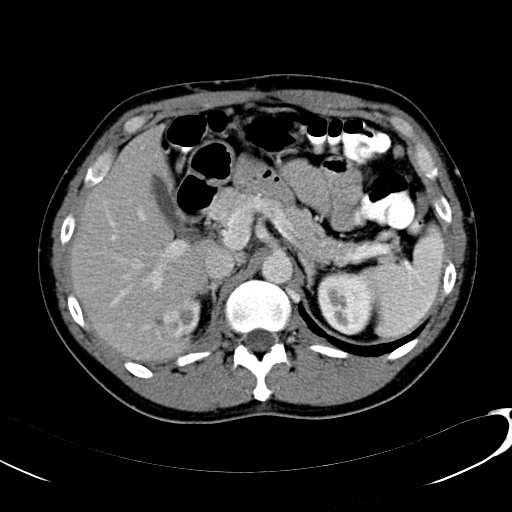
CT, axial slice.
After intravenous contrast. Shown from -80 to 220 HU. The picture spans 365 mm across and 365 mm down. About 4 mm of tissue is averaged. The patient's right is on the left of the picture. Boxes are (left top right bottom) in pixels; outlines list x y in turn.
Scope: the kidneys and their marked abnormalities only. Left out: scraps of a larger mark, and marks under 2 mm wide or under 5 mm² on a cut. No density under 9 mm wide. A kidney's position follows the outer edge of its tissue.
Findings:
Right kidney tissue: outline (187 298 198 300 201 303 201 311 199 312 198 325 191 334 172 336 166 330 162 317 170 306 180 303), at the level of its upper third. Left kidney tissue: outline (335 274 358 275 363 282 369 282 372 285 372 317 370 318 369 324 366 326 365 330 363 330 359 334 348 335 344 334 343 332 335 330 328 323 327 319 324 317 323 312 321 311 320 304 318 303 318 286 320 285 321 281 325 276), cut through its upper third.
No lesion is recorded in either kidney on this cut.